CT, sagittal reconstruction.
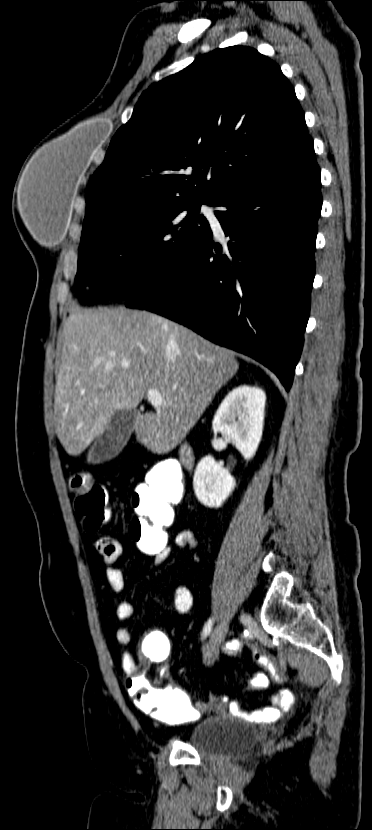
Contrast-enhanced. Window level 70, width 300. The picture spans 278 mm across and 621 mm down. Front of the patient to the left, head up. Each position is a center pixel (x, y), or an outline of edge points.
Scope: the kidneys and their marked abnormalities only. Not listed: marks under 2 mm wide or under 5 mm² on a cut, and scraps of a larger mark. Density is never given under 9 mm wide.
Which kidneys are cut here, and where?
Right kidney tissue: in two parts, outline (206, 455) (211, 455) (218, 462) (218, 464) (235, 480) (236, 489) (230, 493) (223, 507) (206, 507) (197, 499) (193, 489) (194, 473) (197, 464) and outline (240, 385) (258, 385) (267, 394) (266, 415) (264, 427) (259, 442) (259, 447) (256, 450) (255, 455) (252, 457) (252, 459) (249, 459) (246, 461) (226, 435) (223, 433) (214, 433) (212, 429) (213, 417) (217, 412) (217, 409) (224, 397) (232, 389).
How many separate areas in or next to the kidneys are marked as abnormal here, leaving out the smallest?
None.
The right kidney shows no marked abnormality here.